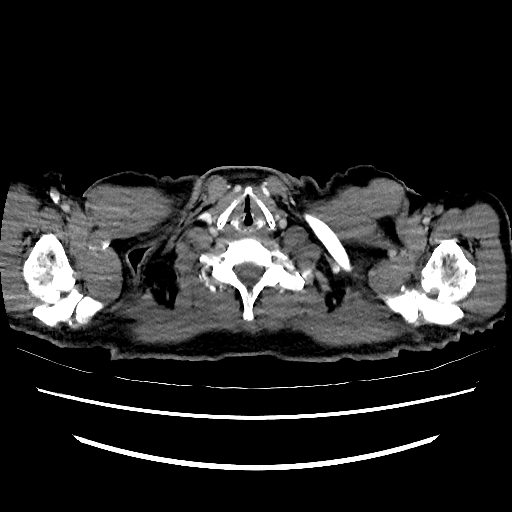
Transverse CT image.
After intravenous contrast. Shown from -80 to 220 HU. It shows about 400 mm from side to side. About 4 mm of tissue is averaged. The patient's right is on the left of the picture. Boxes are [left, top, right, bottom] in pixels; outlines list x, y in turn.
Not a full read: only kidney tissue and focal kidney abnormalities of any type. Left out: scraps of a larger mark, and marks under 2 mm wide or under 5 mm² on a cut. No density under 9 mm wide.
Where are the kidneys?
No kidney is on this slice, which lies roughly 25 cm above the level of the kidneys.
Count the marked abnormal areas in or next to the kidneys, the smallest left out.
None.